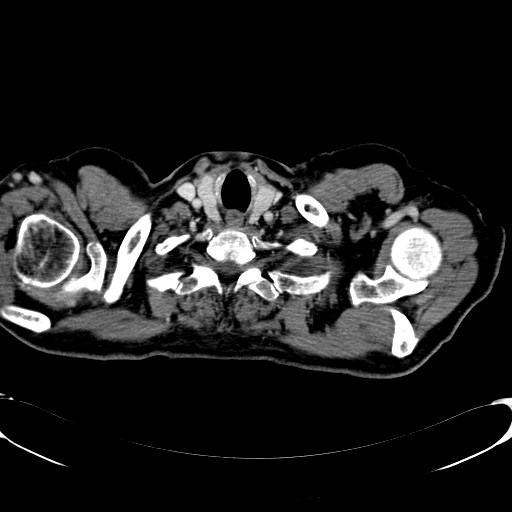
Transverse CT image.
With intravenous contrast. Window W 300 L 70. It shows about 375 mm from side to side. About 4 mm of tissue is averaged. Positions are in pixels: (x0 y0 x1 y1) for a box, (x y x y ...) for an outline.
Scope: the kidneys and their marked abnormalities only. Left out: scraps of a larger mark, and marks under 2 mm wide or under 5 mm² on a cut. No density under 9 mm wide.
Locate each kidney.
No kidney is on this slice, which lies roughly 27 cm above the level of the kidneys.
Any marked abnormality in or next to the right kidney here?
No.
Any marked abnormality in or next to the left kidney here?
No.